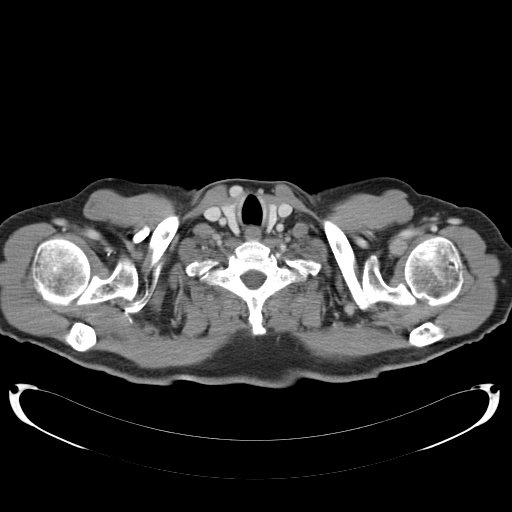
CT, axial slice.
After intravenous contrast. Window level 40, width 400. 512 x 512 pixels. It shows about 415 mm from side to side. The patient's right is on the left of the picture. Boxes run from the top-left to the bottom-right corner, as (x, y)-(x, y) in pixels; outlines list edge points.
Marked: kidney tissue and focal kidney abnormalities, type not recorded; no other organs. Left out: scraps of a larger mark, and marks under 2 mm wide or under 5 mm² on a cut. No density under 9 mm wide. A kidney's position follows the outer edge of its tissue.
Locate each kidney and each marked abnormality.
No kidney is on this slice, which lies about 25 cm above the level of the kidneys.